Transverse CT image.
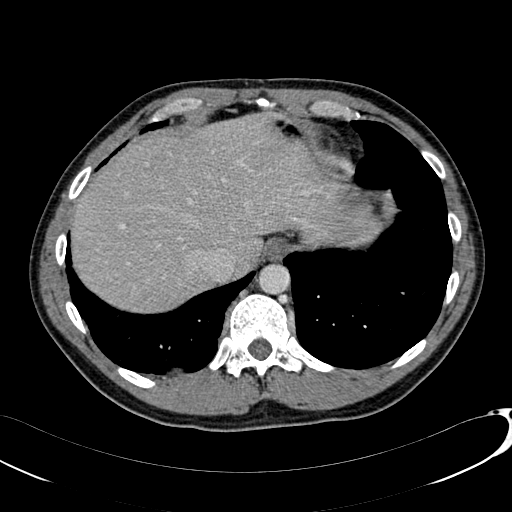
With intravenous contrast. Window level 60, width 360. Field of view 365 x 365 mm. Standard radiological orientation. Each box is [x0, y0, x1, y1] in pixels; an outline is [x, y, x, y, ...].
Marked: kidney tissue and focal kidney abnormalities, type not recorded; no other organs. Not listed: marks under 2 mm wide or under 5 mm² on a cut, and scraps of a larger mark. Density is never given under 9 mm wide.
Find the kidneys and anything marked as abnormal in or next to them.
The slice lies above the level of the kidneys, by about 4 cm; no kidney tissue is cut.